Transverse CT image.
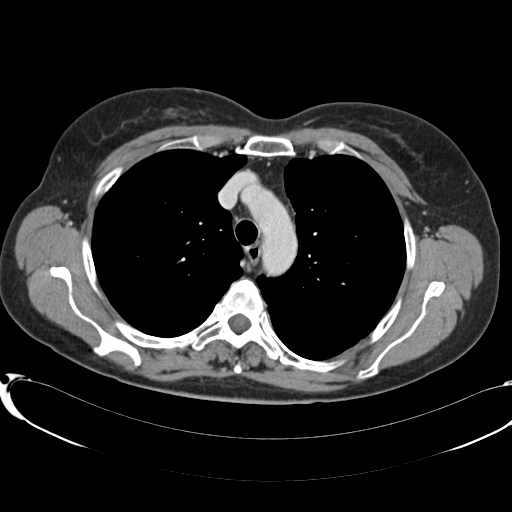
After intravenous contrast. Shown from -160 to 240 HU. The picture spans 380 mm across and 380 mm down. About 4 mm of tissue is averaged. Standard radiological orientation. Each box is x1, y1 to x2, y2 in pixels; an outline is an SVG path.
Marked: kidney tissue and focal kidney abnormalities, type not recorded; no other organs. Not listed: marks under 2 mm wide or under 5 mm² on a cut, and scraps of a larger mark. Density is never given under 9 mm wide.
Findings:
No kidney is on this slice, which lies about 22 cm above the level of the kidneys.